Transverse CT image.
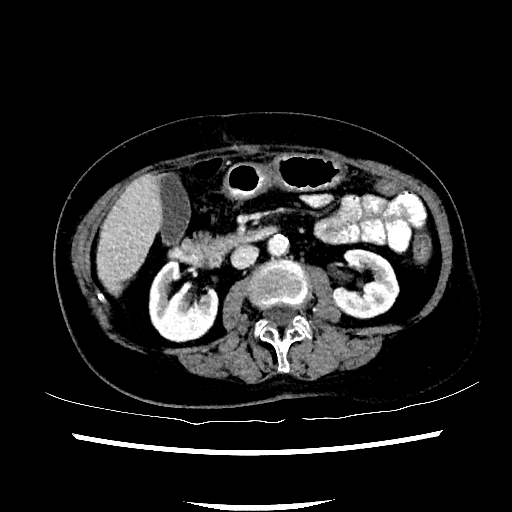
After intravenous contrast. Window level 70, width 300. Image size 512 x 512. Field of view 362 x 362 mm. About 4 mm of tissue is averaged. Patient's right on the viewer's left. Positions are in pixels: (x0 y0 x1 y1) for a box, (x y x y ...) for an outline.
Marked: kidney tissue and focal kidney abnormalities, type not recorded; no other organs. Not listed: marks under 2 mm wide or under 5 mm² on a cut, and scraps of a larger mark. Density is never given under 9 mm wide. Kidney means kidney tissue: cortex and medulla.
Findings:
Right kidney (148 260 221 343), at the level of its interpolar region. Left kidney tissue: (332 248 402 319); the slice crosses its interpolar region.
No abnormality is recorded in either kidney on this cut.